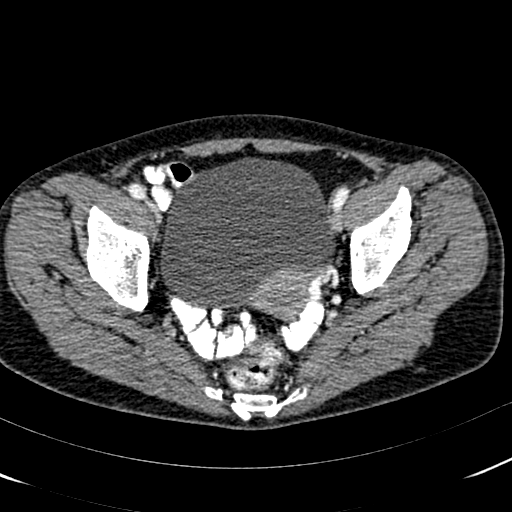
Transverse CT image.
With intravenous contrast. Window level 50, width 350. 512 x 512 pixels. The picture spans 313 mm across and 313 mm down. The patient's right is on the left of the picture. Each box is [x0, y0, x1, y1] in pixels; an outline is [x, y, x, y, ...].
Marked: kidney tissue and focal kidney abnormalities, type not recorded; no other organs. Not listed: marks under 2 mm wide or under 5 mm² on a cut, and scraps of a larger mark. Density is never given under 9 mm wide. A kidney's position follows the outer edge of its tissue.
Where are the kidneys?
The slice lies below the level of the kidneys, by roughly 14 cm; no kidney tissue is cut.
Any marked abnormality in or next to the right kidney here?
No.
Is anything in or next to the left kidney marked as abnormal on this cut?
No.